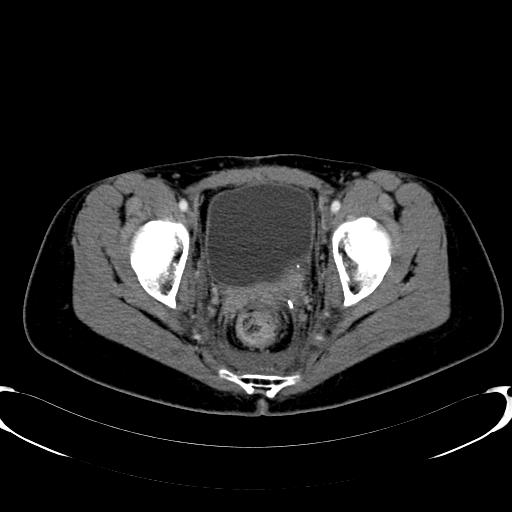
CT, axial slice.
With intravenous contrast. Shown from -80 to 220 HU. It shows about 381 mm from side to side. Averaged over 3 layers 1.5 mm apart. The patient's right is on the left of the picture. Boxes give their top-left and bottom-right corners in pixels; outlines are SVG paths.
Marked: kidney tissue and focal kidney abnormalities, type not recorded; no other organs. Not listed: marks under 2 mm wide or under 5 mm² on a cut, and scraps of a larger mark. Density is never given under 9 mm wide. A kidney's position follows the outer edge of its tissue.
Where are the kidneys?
The slice lies below the level of the kidneys, by about 13 cm; no kidney tissue is cut.
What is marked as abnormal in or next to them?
None.